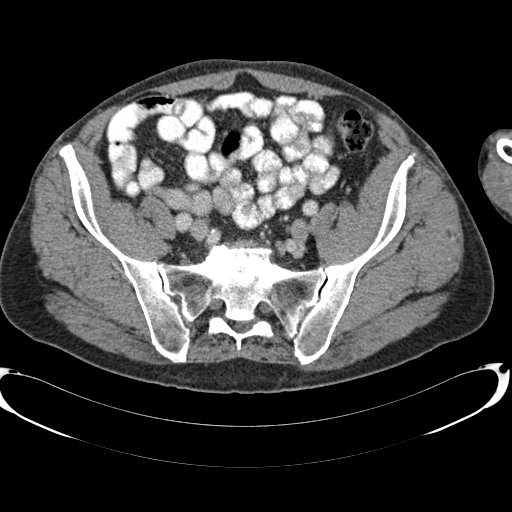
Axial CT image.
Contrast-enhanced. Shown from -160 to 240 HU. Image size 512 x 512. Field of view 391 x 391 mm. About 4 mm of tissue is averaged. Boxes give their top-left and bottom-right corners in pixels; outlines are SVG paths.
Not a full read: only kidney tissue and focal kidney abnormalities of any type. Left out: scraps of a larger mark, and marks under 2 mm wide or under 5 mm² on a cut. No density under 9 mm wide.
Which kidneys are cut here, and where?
The slice lies below the level of the kidneys, by about 8 cm; no kidney tissue is cut.
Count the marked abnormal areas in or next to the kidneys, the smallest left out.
None.